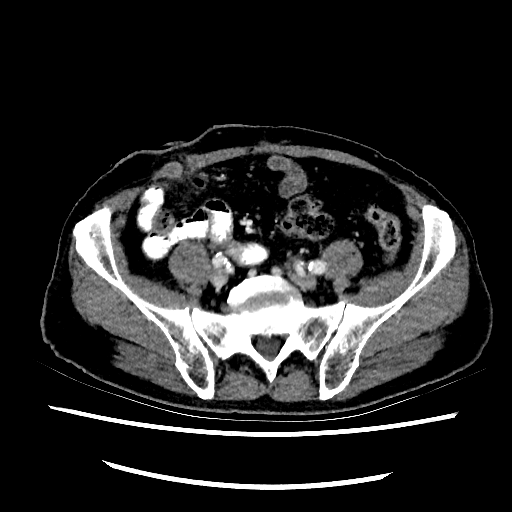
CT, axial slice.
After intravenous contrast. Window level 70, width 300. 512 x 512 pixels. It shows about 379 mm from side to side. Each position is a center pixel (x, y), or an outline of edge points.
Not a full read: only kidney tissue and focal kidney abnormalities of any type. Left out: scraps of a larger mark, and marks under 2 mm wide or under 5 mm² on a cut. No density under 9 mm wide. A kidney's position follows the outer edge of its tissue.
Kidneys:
The slice lies below the level of the kidneys, by roughly 8 cm; no kidney tissue is cut.